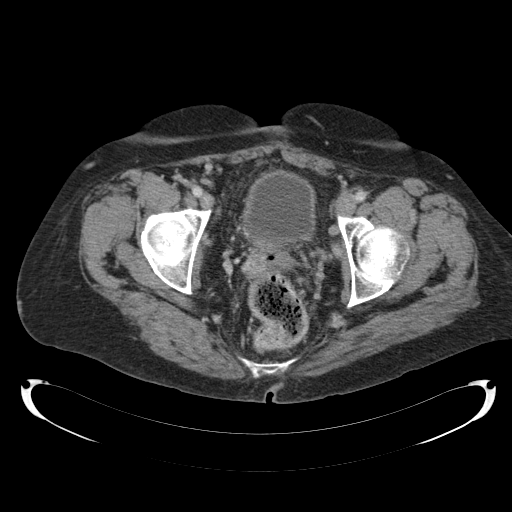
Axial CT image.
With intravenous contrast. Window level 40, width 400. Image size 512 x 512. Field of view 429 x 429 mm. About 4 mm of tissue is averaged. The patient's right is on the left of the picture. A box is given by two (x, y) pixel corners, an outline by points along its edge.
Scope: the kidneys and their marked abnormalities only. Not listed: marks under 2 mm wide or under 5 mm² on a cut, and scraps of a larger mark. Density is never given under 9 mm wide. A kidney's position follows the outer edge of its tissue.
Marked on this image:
No kidney is on this slice, which lies about 15 cm below the level of the kidney.